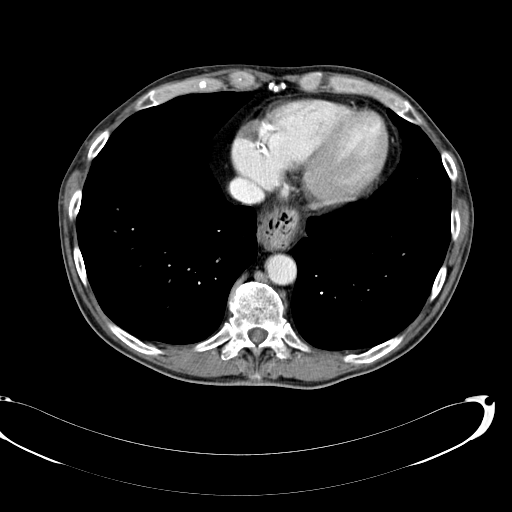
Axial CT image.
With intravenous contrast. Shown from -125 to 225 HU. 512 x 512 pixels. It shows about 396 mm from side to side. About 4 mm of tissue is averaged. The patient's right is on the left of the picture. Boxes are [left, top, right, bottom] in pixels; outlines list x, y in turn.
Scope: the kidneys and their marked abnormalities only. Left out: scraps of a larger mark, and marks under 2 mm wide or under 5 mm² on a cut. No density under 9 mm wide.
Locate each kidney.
No kidney is on this slice, which lies about 5 cm above the level of the kidney.
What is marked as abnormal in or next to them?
None.